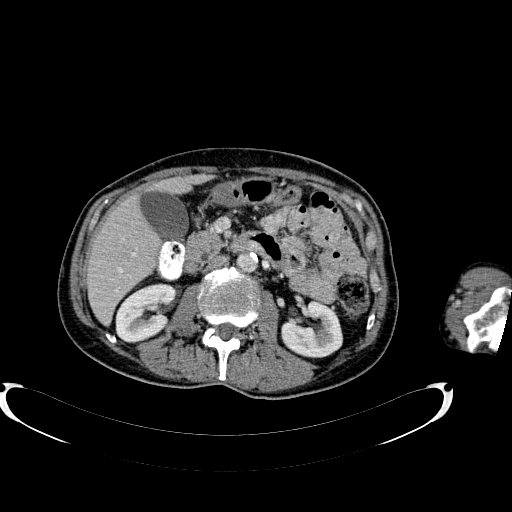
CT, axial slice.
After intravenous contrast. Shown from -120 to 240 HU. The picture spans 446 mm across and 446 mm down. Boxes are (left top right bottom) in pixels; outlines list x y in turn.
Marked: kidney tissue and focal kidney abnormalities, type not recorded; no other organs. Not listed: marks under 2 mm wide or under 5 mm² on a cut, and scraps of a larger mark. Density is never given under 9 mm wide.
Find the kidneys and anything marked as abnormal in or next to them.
Right kidney tissue: (114 282 177 344); the slice crosses its middle third. Left kidney (279 300 345 360), at the level of its middle third.
No focal abnormality is marked in either kidney on this image.